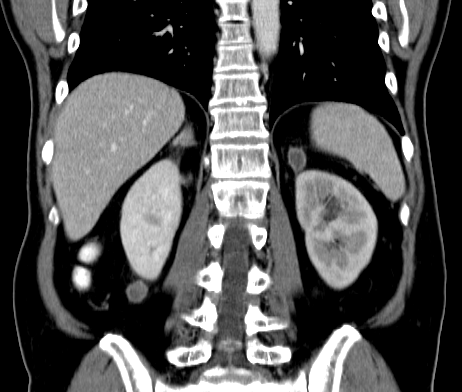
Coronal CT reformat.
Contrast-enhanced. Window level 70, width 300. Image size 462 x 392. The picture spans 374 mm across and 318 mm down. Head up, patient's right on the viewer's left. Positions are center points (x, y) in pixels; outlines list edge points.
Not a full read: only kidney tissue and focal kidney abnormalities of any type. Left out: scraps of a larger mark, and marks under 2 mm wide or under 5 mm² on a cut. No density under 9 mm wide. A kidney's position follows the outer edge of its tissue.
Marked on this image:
Right kidney tissue: outline (165, 160) (169, 160) (178, 169) (179, 172) (181, 194) (180, 220) (176, 227) (172, 245) (170, 247) (168, 255) (158, 277) (154, 279) (147, 279) (134, 270) (132, 264) (128, 259) (121, 238) (121, 217) (126, 197) (133, 188) (133, 184) (135, 181) (149, 169) (152, 168) (154, 165) (156, 165) (160, 161). Left kidney tissue: outline (304, 170) (318, 170) (322, 172) (327, 172) (351, 183) (364, 196) (375, 214) (377, 221) (377, 239) (374, 252) (369, 264) (359, 275) (359, 277) (353, 284) (346, 288) (335, 289) (328, 285) (319, 275) (308, 255) (305, 242) (305, 233) (298, 221) (296, 212) (296, 175).
The left kidney shows no marked focal lesion here.